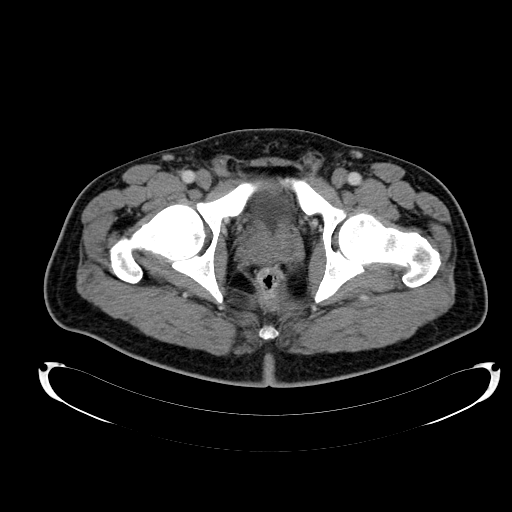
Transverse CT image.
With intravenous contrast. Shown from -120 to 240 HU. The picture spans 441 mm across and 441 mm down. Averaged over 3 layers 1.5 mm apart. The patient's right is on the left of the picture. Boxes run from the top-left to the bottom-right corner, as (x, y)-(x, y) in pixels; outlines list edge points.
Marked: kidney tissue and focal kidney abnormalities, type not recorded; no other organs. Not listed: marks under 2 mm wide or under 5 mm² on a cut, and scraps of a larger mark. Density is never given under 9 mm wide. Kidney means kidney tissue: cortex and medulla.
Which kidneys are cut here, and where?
The slice lies below the level of the kidneys, by roughly 17 cm; no kidney tissue is cut.
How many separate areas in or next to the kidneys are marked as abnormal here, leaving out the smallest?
None.